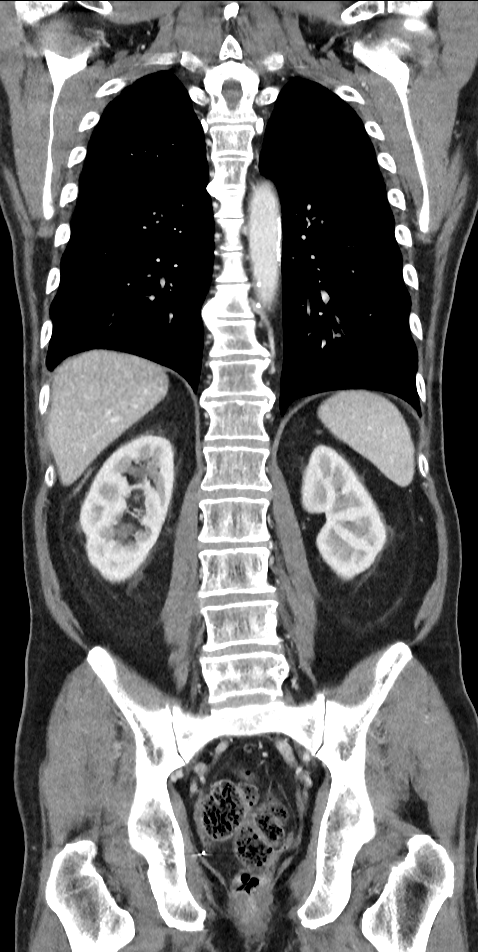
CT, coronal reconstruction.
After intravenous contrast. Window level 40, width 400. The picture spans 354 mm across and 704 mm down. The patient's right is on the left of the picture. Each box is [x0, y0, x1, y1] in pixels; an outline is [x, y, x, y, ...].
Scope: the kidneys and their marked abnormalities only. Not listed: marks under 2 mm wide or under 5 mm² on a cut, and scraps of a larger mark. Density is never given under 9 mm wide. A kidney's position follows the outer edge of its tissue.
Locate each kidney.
Right kidney [78, 433, 176, 584]. Left kidney [300, 442, 389, 581].
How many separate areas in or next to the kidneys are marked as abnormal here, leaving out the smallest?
None to list on this cut.
No focal abnormality is marked in the left kidney on this image.